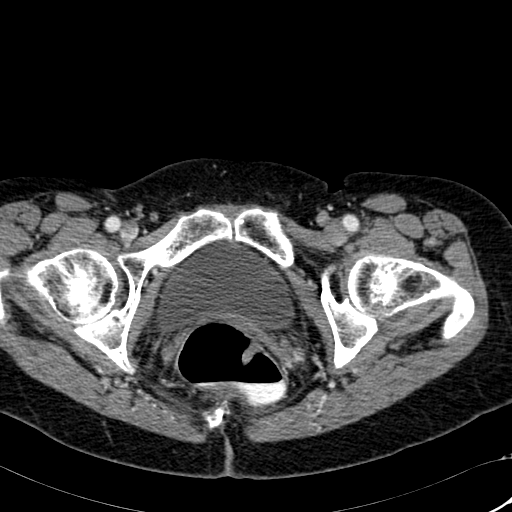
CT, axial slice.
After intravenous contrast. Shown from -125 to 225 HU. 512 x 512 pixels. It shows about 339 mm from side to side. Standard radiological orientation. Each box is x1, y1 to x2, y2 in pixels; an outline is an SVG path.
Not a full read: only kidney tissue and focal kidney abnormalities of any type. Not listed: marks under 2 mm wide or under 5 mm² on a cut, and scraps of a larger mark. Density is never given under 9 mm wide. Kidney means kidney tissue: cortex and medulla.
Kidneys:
No kidney is on this slice, which lies about 18 cm below the level of the kidney.